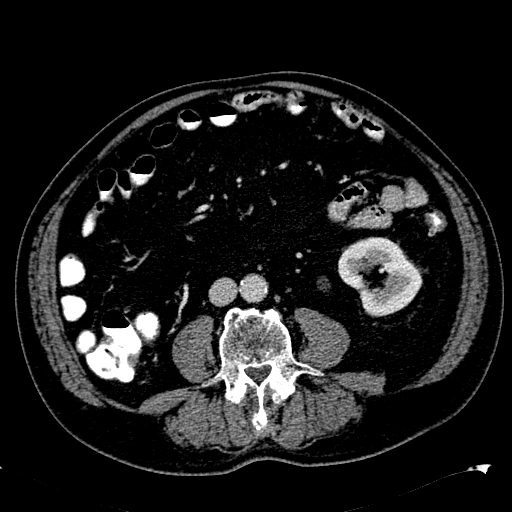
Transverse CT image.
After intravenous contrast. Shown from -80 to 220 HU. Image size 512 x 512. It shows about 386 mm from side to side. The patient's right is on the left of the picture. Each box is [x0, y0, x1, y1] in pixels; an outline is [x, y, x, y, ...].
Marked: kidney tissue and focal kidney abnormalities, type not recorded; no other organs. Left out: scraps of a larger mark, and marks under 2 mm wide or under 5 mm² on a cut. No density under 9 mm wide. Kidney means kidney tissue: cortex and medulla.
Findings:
The right kidney is absent. Left kidney tissue: outline [371, 237, 383, 237, 397, 244, 405, 253, 407, 259, 414, 264, 414, 266, 418, 269, 420, 275, 422, 276, 422, 285, 420, 286, 420, 289, 418, 293, 415, 295, 413, 301, 405, 308, 399, 310, 398, 312, 390, 314, 389, 316, 374, 317, 366, 313, 366, 311, 363, 309, 361, 297, 359, 296, 359, 291, 356, 288, 353, 288, 351, 285, 346, 284, 342, 280, 340, 272, 338, 271, 338, 263, 340, 262, 342, 253, 345, 249, 347, 249, 350, 245, 357, 243, 358, 241, 370, 239].
The left kidney shows no marked abnormality here.